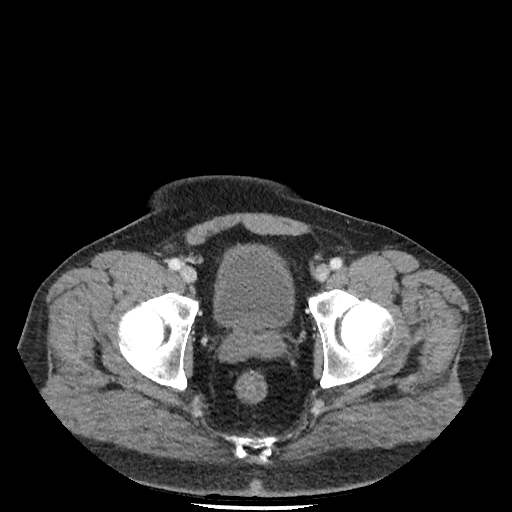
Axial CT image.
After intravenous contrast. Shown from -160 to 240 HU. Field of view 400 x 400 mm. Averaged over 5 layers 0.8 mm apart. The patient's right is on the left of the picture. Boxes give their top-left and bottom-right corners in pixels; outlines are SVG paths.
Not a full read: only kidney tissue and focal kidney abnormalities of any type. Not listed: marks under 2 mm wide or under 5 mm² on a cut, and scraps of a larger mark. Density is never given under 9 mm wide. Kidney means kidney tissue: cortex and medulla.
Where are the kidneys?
No kidney is on this slice, which lies roughly 15 cm below the level of the kidney.
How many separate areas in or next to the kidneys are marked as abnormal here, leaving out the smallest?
None.